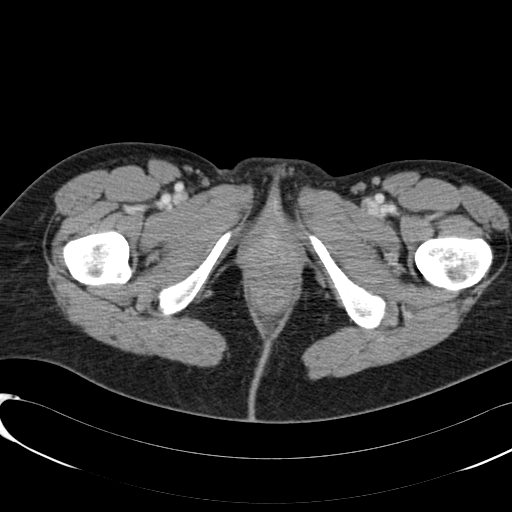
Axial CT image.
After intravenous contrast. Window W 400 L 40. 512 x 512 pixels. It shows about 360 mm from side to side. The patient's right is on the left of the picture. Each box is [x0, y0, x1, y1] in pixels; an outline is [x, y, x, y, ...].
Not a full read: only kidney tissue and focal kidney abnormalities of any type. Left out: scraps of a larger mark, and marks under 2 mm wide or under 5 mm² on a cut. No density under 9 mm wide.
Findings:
The slice lies below the level of the kidneys, by about 21 cm; no kidney tissue is cut.